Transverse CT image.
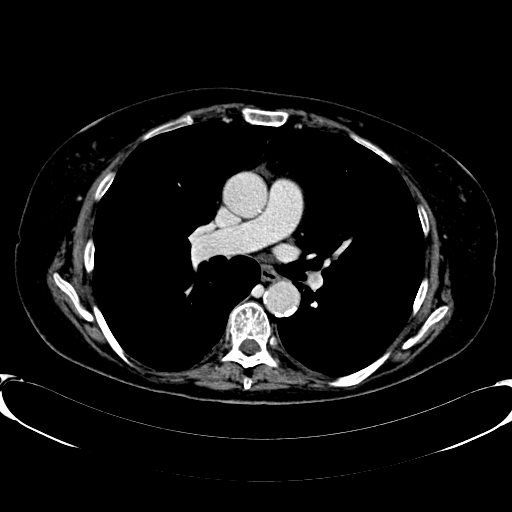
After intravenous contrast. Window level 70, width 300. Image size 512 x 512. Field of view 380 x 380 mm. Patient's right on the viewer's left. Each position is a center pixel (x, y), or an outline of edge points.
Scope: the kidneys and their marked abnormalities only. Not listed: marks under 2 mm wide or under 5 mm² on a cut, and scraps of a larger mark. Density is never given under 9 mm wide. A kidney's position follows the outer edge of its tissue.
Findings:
No kidney is on this slice, which lies roughly 18 cm above the level of the kidney.